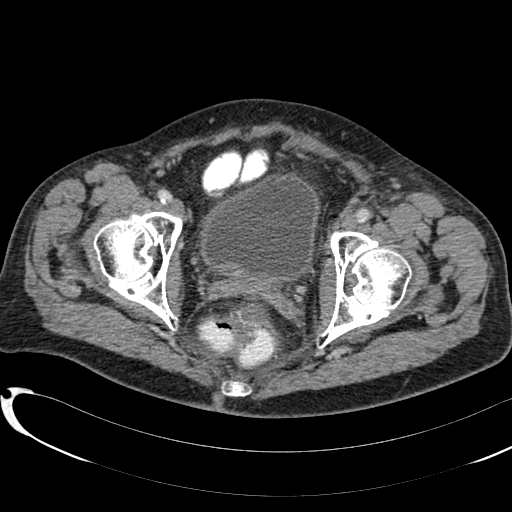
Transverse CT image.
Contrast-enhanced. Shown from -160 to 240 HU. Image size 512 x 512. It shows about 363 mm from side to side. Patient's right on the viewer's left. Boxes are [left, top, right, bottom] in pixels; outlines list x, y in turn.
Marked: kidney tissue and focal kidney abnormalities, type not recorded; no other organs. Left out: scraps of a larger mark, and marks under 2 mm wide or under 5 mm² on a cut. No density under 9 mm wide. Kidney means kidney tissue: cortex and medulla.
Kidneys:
The slice lies below the level of the kidneys, by about 12 cm; no kidney tissue is cut.